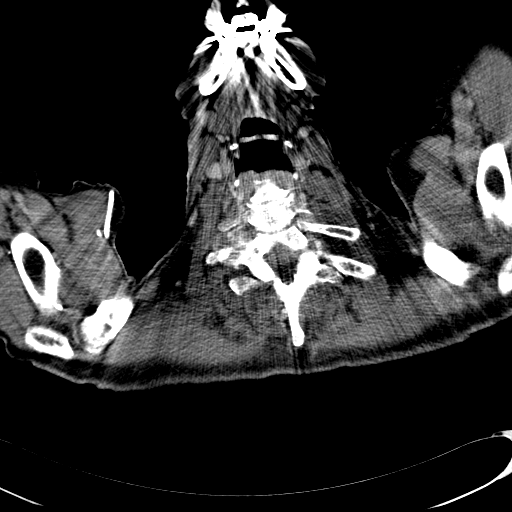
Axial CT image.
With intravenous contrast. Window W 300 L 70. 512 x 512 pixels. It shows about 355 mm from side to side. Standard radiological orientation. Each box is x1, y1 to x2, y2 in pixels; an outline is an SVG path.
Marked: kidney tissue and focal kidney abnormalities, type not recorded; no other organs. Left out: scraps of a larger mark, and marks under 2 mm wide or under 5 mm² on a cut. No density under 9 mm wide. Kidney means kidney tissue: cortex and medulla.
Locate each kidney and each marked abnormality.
No kidney is on this slice, which lies roughly 27 cm above the level of the kidneys.